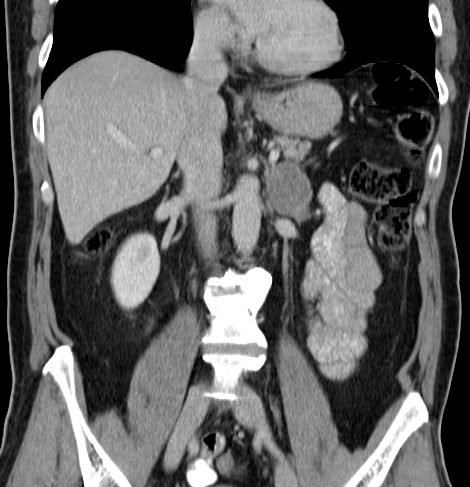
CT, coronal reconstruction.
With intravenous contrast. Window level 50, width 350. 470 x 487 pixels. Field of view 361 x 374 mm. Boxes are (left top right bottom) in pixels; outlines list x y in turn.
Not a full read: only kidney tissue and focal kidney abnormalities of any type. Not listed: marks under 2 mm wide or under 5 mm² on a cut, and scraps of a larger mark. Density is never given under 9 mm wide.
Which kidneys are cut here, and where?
The right renal parenchyma is at (109 231 162 311). The left kidney is not seen on this cut.
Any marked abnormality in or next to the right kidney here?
No. The right kidney shows no marked abnormality here.
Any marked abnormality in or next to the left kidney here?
No.